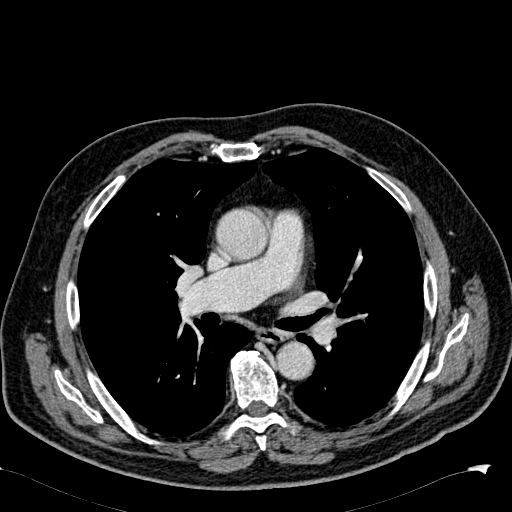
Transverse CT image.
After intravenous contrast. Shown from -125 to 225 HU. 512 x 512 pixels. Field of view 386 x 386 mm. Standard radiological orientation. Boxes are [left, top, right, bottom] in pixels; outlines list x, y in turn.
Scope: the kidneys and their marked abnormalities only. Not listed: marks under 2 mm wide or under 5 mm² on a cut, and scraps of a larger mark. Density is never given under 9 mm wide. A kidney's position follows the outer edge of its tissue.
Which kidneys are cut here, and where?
This slice is roughly 18 cm above the level of the kidney and shows no kidney.
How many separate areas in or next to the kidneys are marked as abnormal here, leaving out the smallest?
None.